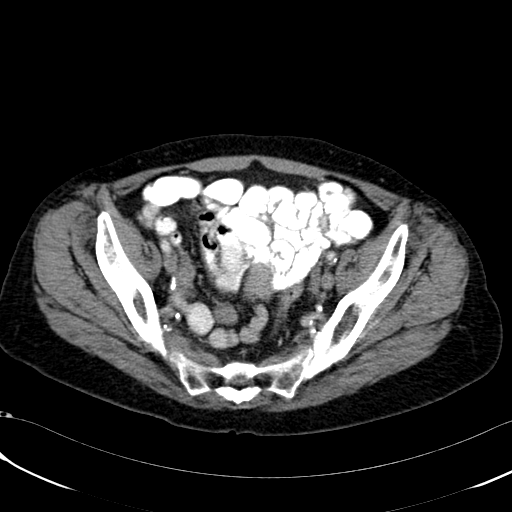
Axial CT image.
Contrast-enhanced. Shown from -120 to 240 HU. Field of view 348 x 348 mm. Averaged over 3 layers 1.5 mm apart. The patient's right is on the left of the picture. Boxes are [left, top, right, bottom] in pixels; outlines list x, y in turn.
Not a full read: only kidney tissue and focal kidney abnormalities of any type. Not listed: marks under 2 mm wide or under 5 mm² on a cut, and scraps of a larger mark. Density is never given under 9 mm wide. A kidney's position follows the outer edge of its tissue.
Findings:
The slice lies below the level of the kidneys, by roughly 10 cm; no kidney tissue is cut.